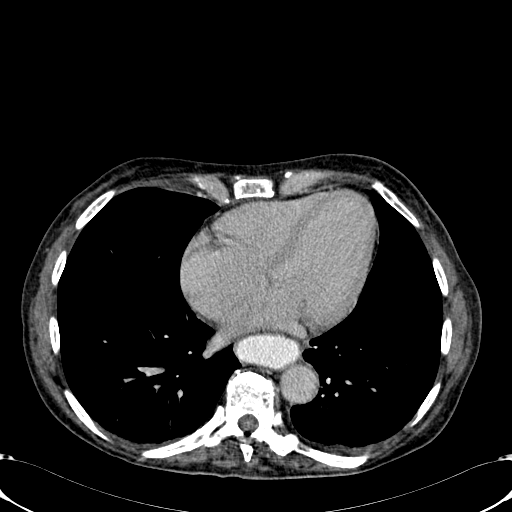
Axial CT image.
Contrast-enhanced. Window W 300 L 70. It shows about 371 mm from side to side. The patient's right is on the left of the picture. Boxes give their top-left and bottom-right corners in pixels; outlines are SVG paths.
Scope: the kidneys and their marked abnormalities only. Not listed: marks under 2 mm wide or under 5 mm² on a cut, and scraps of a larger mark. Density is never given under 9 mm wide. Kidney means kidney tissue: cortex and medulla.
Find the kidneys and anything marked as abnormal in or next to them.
This slice is about 12 cm above the level of the kidneys and shows no kidney.